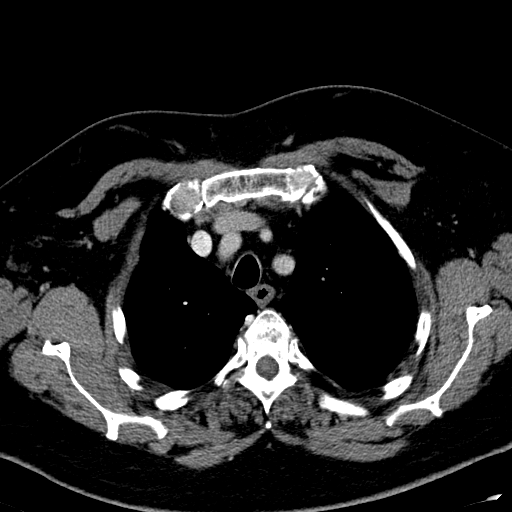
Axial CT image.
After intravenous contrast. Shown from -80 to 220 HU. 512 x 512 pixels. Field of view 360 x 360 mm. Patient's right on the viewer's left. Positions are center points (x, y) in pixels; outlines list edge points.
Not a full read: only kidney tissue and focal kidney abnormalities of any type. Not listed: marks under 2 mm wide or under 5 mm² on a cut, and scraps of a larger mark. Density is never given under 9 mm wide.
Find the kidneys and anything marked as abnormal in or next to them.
The slice lies above the level of the kidneys, by roughly 22 cm; no kidney tissue is cut.